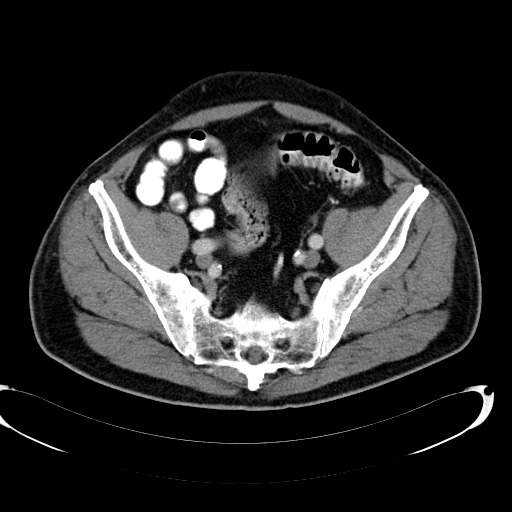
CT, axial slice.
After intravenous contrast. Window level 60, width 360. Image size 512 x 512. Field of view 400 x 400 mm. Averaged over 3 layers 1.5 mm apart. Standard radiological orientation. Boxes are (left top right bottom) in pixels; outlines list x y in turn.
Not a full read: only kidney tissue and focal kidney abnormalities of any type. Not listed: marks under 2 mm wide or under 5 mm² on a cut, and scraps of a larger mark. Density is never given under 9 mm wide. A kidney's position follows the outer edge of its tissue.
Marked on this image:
This slice is about 10 cm below the level of the kidney and shows no kidney.